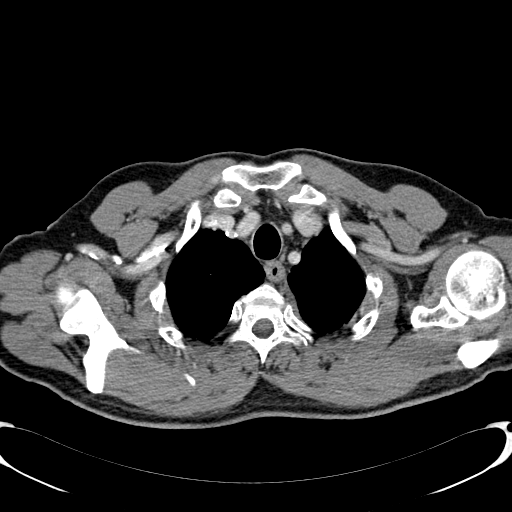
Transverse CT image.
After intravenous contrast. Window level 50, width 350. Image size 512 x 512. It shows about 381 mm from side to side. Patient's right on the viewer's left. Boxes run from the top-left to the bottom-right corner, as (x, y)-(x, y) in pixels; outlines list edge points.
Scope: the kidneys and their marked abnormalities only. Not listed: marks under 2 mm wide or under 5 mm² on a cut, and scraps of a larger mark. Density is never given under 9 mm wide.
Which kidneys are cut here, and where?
No kidney is on this slice, which lies roughly 25 cm above the level of the kidneys.
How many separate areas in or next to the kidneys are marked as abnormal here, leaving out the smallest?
None.